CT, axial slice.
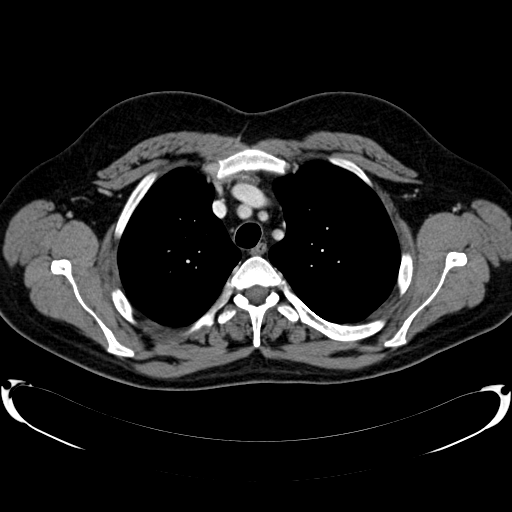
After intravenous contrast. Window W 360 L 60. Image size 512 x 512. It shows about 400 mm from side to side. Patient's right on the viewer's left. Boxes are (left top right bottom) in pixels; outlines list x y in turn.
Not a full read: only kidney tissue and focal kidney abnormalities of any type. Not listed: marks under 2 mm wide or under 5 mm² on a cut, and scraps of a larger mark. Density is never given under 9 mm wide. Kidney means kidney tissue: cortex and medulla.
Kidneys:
This slice is about 23 cm above the level of the kidneys and shows no kidney.